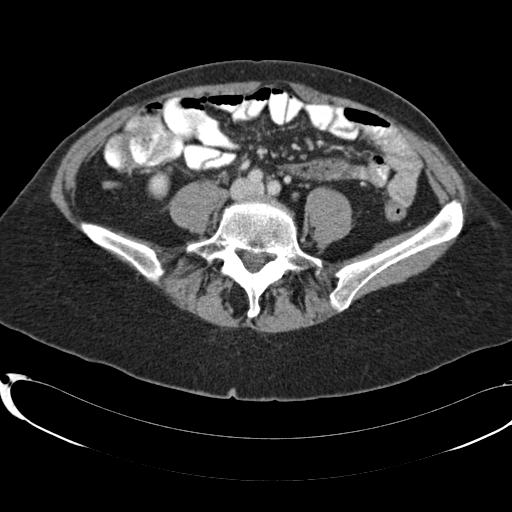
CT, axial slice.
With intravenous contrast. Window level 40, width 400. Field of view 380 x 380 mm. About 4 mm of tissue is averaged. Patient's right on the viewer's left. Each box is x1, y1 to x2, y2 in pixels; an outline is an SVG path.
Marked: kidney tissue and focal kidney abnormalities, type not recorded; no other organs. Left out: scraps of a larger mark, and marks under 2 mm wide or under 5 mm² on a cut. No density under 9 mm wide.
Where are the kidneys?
Right kidney x1=149 y1=172 x2=170 y2=197, cut through its lower third. No left kidney on this image.
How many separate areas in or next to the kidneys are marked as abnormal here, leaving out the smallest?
None.
No focal abnormality is marked in the right kidney on this image.